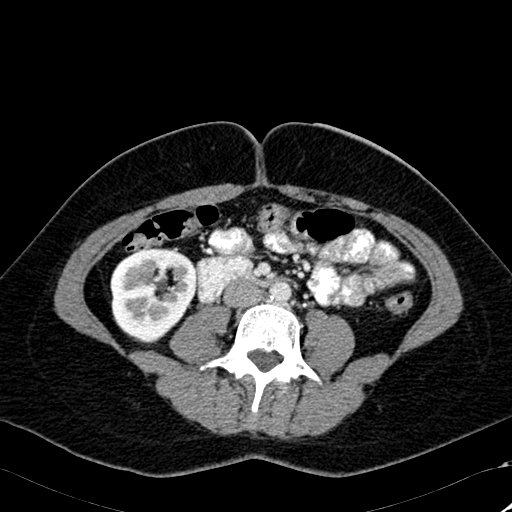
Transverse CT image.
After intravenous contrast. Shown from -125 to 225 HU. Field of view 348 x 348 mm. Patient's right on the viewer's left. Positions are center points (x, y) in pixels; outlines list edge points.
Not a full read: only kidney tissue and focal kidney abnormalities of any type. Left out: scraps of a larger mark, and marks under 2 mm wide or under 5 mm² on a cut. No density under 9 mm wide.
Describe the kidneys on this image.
Right kidney tissue: outline (149, 249) (171, 250) (183, 255) (190, 260) (196, 272) (196, 291) (185, 313) (174, 326) (160, 339) (152, 342) (143, 342) (127, 334) (116, 323) (112, 306) (113, 294) (111, 287) (111, 277) (113, 277) (116, 268) (129, 256). The left kidney is not seen on this cut.
The right kidney shows no marked focal lesion here.